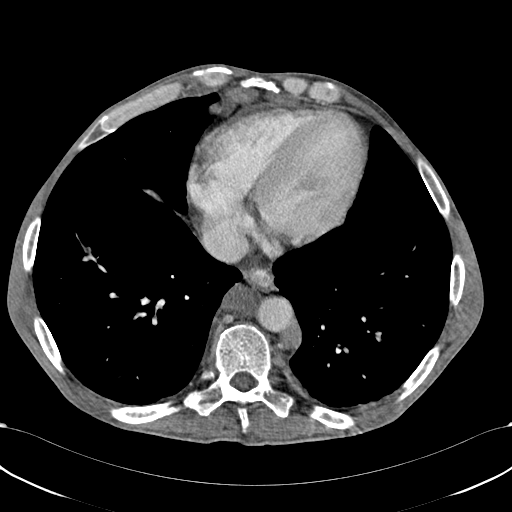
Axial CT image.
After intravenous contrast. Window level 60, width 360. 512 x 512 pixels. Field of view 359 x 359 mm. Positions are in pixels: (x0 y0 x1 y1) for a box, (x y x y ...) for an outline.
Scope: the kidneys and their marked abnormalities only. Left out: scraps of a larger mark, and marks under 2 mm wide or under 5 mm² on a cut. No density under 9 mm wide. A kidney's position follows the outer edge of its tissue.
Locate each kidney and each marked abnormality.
This slice is roughly 11 cm above the level of the kidney and shows no kidney.